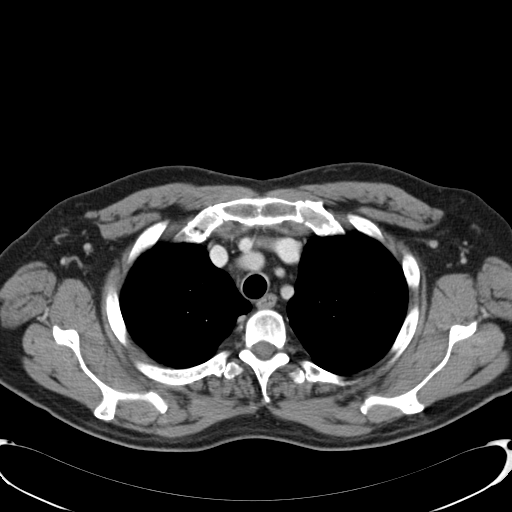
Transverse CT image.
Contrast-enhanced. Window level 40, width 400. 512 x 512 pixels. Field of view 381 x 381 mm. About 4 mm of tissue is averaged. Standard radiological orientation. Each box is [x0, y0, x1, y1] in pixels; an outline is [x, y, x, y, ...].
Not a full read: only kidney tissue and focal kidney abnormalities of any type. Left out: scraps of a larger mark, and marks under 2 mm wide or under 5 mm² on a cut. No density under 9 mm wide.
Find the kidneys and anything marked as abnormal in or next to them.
This slice is about 25 cm above the level of the kidneys and shows no kidney.